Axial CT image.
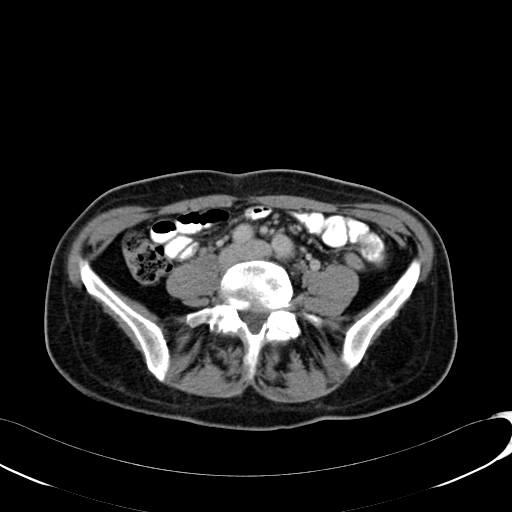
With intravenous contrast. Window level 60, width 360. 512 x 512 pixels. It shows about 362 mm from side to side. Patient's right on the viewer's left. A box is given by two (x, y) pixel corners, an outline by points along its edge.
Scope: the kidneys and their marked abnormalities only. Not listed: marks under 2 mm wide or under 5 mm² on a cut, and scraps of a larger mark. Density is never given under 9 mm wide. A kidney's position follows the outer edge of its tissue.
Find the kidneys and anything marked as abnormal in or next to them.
The slice lies below the level of the kidneys, by roughly 5 cm; no kidney tissue is cut.